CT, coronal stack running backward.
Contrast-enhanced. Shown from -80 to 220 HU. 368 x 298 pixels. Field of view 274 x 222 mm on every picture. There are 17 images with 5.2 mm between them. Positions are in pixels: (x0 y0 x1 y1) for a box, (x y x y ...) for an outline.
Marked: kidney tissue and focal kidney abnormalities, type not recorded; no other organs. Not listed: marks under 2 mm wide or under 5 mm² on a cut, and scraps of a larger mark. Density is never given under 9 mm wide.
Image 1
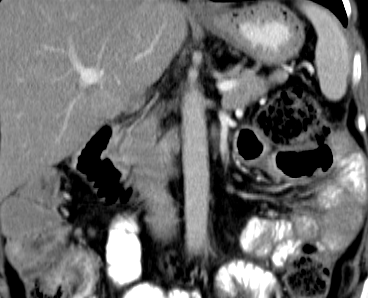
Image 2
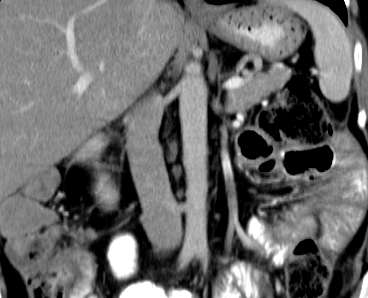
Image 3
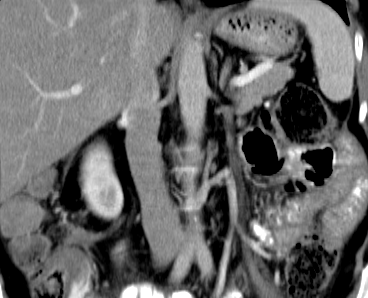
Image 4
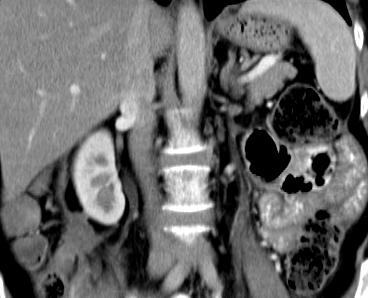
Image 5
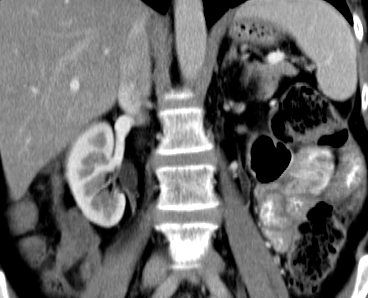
Right kidney: first seen on image 2. On image 2, right kidney (95 183 118 210). Images 1 to 5: no abnormality recorded.
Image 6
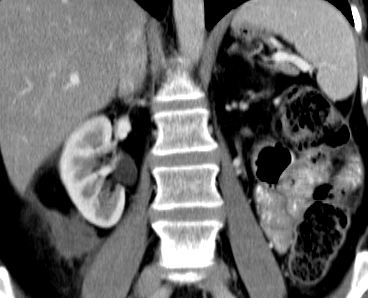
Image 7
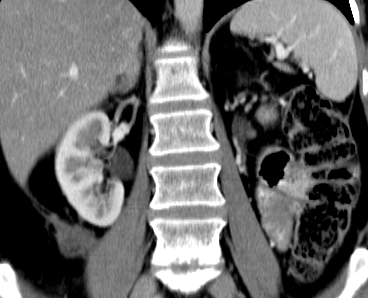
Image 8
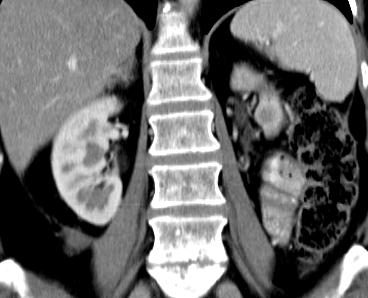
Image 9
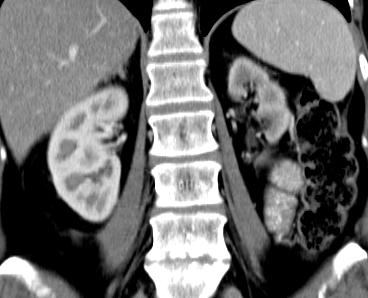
The left kidney comes into view on image 7. On image 9, right kidney (46 85 129 224). Images 6 to 9: no abnormality recorded.
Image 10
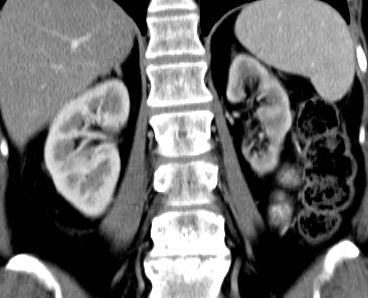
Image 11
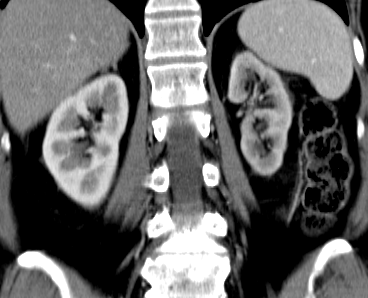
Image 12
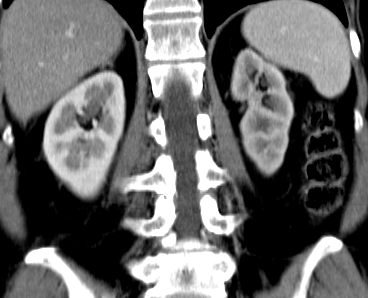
On image 10, right kidney (42 77 132 219) and left kidney (224 50 295 177). No abnormality is marked on images 10 to 12.
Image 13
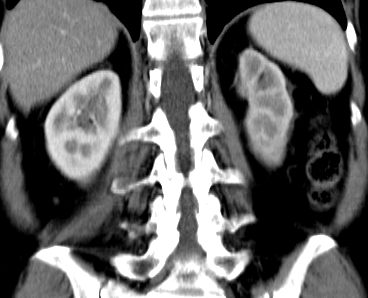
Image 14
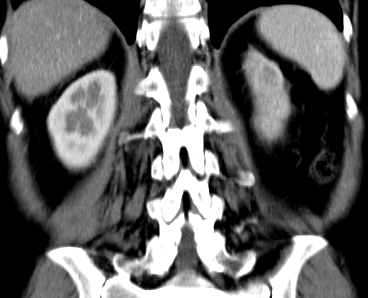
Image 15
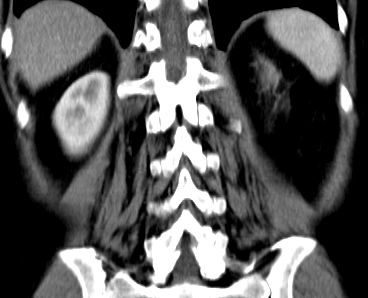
Image 14: right kidney (46 67 118 171) and left kidney (242 47 293 143). No abnormality is marked on images 13 to 15. The left kidney ends on image 15.
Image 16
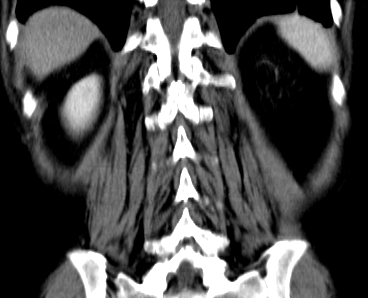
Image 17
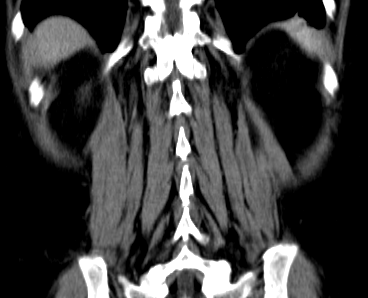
On image 16, right kidney (61 71 104 133). No abnormality is marked on images 16 to 17. Right kidney: last seen on image 16.
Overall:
The right kidney measures about 13 cm from pole to pole (tissue volume about 200 mL), with no marked abnormalities.
The left kidney measures about 9.5 cm from pole to pole (tissue volume about 70 mL), with no marked abnormalities.